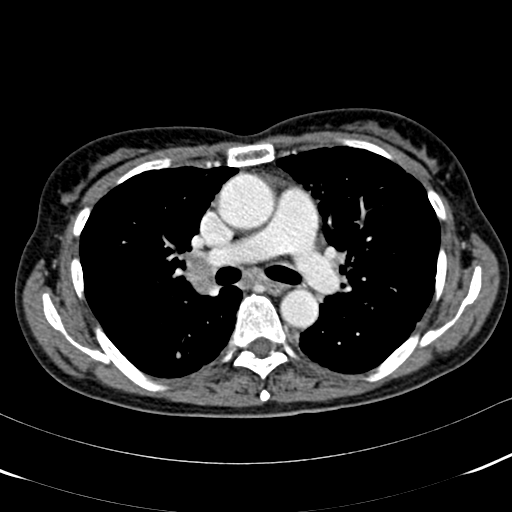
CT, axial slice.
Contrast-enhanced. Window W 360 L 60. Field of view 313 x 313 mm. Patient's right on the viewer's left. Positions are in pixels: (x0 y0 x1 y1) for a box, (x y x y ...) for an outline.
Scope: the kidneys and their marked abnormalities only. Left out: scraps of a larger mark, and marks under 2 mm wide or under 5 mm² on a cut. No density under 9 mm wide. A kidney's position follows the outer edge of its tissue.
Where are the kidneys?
The slice lies above the level of the kidneys, by roughly 13 cm; no kidney tissue is cut.
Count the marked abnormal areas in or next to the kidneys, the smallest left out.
None.